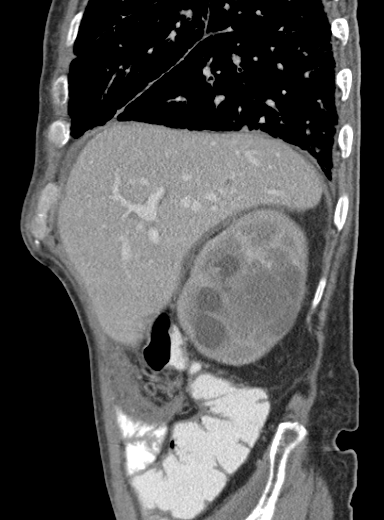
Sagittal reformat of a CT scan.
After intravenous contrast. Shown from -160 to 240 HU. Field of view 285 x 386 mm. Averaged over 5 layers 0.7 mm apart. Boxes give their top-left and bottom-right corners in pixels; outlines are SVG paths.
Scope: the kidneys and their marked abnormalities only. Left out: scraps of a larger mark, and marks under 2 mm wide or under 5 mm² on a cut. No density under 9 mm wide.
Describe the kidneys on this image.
Right kidney tissue: outline M262 210H276L287 216L294 223L299 233L304 238L306 245L309 249L306 255V281L302 285L295 263L292 260L287 259L252 260L247 262L235 273H231L227 270L222 274L212 275L210 277V284L215 290L207 289L201 295L199 304V333L201 336L200 341L207 348H213L221 342L228 341L231 338L230 327L221 316L227 311L233 312L238 317L237 321L239 323L266 326L272 333H286L273 345L268 346L266 348V351L260 358L250 363L238 366L222 363L205 356L189 340L186 332L180 325L176 310V302L179 293L183 285L187 281L194 262L203 246L211 238L241 216Z.
[{"finding": "focal lesion", "kidney": "right", "site": "posterior part", "size": "7.1 x 6.1 cm", "density": "about 35 HU inside", "location": "outline M275 259L293 260L296 263L301 283L304 286V289L299 292L297 297L296 318L294 320L293 325L282 333H271L264 326L237 323L238 318L226 307L228 301L226 295L222 291L210 285V276L215 274H233L247 261Z"}]